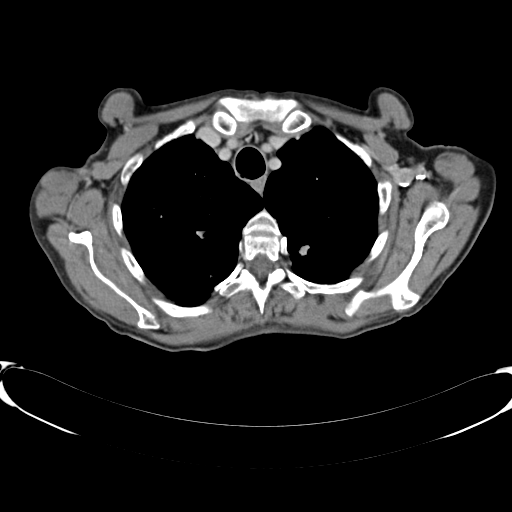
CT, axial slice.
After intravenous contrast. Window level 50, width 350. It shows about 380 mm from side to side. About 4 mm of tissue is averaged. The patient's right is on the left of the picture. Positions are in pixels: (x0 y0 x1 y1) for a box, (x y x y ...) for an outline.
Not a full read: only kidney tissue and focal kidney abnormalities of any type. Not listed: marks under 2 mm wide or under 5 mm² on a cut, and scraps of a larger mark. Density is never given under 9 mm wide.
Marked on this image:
This slice is about 19 cm above the level of the kidneys and shows no kidney.